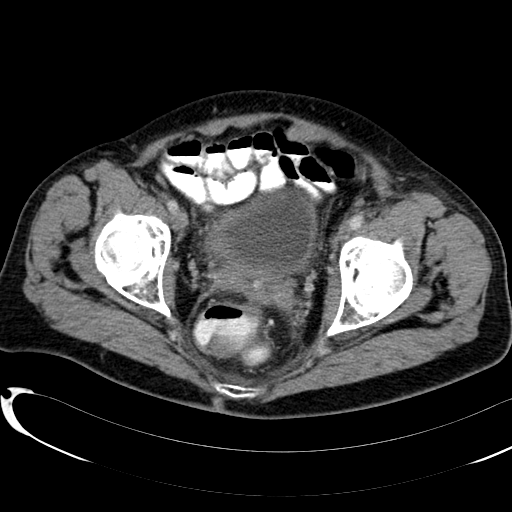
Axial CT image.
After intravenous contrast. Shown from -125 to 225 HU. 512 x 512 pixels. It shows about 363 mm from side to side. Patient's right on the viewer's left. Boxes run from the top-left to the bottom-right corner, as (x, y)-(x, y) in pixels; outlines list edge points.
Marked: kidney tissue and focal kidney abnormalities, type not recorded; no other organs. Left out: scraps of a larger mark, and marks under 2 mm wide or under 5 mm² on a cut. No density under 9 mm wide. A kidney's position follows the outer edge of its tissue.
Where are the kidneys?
This slice is about 11 cm below the level of the kidneys and shows no kidney.
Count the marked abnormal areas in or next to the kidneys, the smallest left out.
None.